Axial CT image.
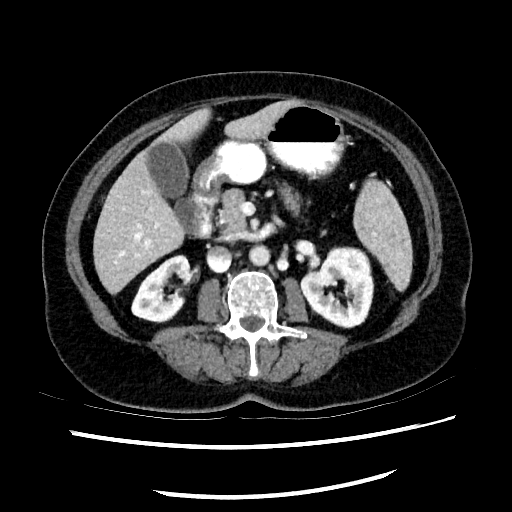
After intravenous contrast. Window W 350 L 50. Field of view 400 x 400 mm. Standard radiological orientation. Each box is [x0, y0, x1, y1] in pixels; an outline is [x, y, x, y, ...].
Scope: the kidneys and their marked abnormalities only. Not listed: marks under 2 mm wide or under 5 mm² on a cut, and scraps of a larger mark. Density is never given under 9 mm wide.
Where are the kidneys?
Right kidney tissue: outline [180, 255, 185, 256, 190, 263, 189, 276, 182, 278, 178, 273, 174, 273, 161, 289, 162, 298, 152, 298, 162, 299, 165, 302, 170, 301, 175, 298, 183, 298, 184, 304, 178, 313, 172, 319, 166, 322, 149, 321, 137, 315, 133, 315, 133, 300, 138, 295, 140, 285, 142, 288, 144, 281, 166, 261]. Left kidney tissue: outline [340, 247, 358, 250, 365, 255, 370, 266, 373, 282, 373, 293, 368, 314, 365, 318, 366, 320, 360, 325, 352, 327, 343, 327, 338, 325, 315, 311, 310, 306, 303, 290, 301, 289, 302, 279, 311, 274, 319, 273, 330, 252, 333, 249].
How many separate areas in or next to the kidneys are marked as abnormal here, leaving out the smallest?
None.
No focal abnormality is marked in either kidney on this image.